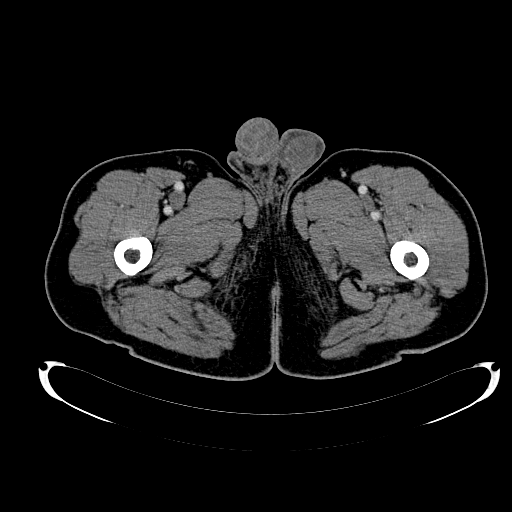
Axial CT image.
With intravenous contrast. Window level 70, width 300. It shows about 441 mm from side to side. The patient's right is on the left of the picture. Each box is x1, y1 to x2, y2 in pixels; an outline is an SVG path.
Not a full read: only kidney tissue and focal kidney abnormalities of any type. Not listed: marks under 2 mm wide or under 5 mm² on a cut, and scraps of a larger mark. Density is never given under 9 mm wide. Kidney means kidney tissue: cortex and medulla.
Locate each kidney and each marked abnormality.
No kidney is on this slice, which lies about 26 cm below the level of the kidneys.